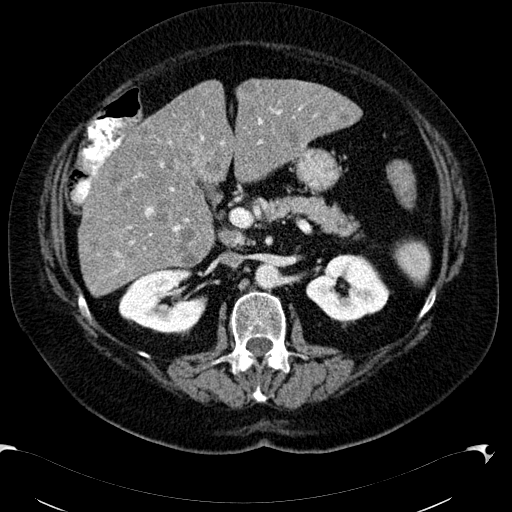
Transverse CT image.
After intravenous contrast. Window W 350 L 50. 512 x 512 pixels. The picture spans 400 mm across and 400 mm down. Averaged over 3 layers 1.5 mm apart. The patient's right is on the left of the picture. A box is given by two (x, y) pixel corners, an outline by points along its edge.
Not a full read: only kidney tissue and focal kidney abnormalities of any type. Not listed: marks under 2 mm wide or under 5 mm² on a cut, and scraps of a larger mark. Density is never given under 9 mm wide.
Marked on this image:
Right kidney tissue: (118, 269)-(208, 335), cut through its middle third. Left kidney (304, 254)-(390, 323).
The right kidney shows no marked abnormality here.